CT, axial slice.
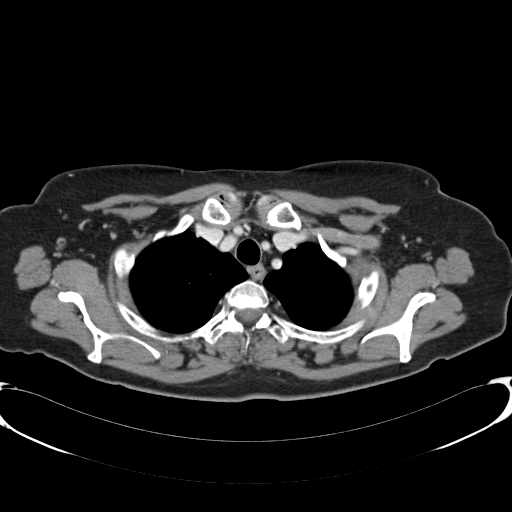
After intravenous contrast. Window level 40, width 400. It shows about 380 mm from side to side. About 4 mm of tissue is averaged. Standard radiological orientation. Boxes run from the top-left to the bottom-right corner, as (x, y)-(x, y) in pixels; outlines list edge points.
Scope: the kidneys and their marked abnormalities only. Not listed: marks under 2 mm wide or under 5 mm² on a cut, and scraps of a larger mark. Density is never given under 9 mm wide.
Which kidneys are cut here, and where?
No kidney is on this slice, which lies about 24 cm above the level of the kidney.
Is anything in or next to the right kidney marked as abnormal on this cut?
No.
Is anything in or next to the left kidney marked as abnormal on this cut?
No.